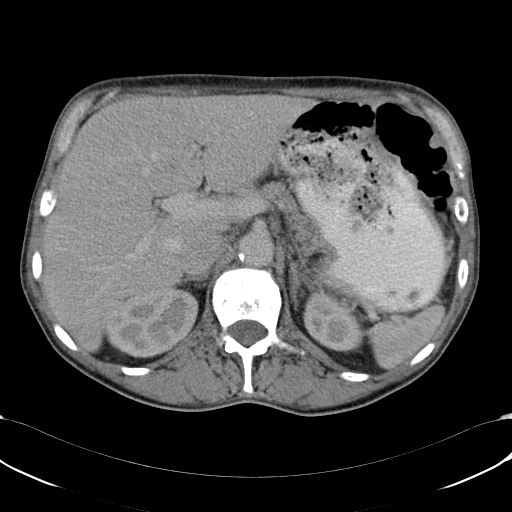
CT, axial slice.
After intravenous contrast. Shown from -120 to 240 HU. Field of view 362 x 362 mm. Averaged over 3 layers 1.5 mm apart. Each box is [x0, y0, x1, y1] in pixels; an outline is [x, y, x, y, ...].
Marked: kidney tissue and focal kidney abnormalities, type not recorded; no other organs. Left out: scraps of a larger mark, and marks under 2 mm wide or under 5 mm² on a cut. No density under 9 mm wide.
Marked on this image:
Right kidney tissue: outline [160, 289, 185, 290, 186, 292, 184, 292, 184, 293, 193, 296, 198, 302, 198, 314, 196, 317, 195, 324, 185, 339, 166, 352, 151, 357, 133, 357, 111, 344, 106, 334, 106, 319, 113, 309, 118, 305, 129, 300, 132, 300, 147, 293]; the slice crosses its upper pole. Left kidney tissue: outline [319, 293, 323, 293, 334, 298, 345, 307, 357, 320, 361, 329, 361, 341, 356, 347, 348, 349, 355, 351, 335, 351, 323, 346, 317, 340, 314, 339, 310, 335, 308, 329, 306, 329, 304, 311, 307, 302, 313, 295]; the slice crosses its upper pole.
No focal abnormality is marked in either kidney on this image.